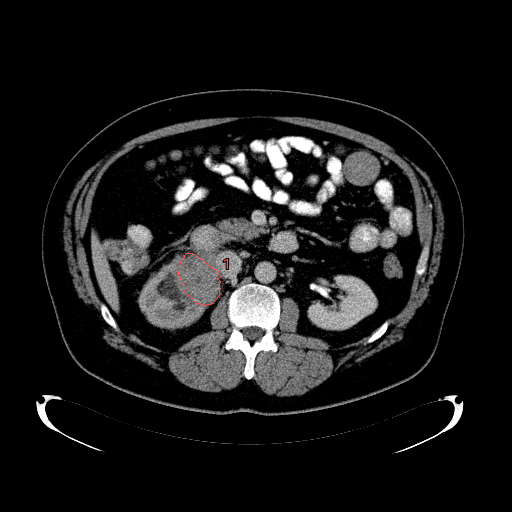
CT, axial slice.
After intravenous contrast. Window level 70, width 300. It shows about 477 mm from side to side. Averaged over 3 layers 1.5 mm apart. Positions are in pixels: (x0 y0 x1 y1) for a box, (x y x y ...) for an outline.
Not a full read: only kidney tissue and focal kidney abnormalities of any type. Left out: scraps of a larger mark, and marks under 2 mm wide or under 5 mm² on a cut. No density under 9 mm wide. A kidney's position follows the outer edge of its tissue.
Right kidney tissue: in two parts, outline (177 255 186 255 186 259 183 261 181 266 180 275 185 285 187 293 194 297 197 302 205 304 212 302 213 304 207 307 197 320 192 324 179 329 162 329 158 328 157 325 152 323 140 309 140 292 143 290 148 280) and (194 254 219 273), cut through its middle third. Left kidney (306 273 379 332), cut through its middle third.
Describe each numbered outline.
1. 50 x 34 mm abnormality of the right kidney, anteromedial part, attenuation near 65 HU, similar to the adjacent parenchyma (60 HU).